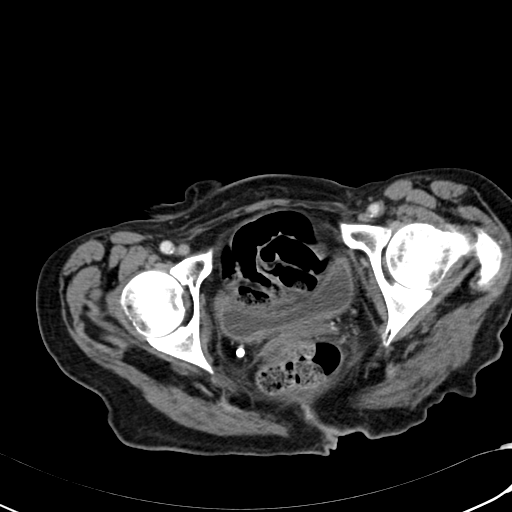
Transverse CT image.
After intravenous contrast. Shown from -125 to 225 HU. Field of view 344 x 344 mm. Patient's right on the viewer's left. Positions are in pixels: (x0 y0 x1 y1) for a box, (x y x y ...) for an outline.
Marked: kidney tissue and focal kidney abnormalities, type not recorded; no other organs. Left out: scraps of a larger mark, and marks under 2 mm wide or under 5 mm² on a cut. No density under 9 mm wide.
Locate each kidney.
This slice is about 16 cm below the level of the kidneys and shows no kidney.
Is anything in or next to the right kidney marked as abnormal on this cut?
No.
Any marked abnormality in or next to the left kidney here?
No.